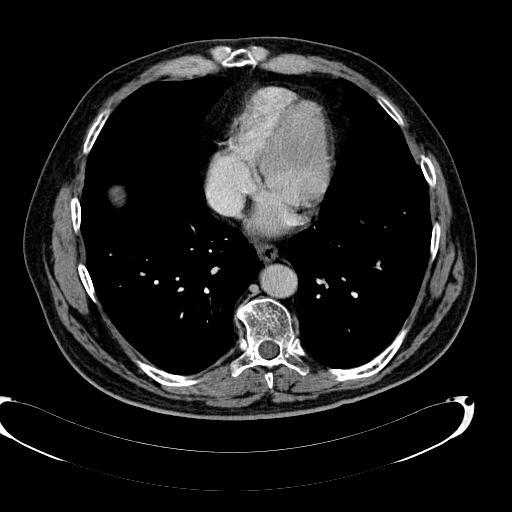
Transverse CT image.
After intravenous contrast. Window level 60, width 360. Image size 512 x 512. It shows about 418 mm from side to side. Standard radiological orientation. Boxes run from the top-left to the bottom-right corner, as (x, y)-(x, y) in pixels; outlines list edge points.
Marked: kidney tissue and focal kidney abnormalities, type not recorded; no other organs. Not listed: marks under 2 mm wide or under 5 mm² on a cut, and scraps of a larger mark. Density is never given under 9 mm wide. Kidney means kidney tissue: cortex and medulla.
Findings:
This slice is about 9 cm above the level of the kidneys and shows no kidney.